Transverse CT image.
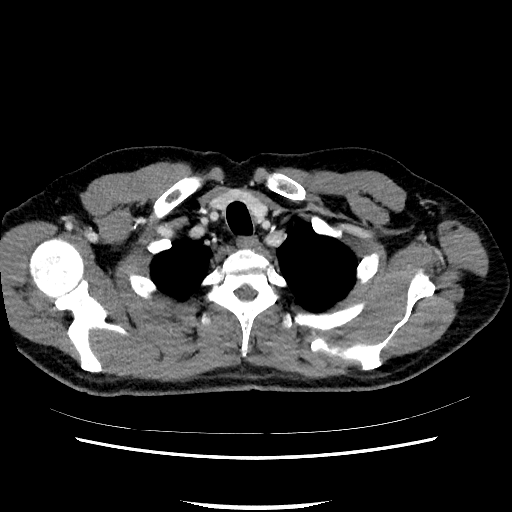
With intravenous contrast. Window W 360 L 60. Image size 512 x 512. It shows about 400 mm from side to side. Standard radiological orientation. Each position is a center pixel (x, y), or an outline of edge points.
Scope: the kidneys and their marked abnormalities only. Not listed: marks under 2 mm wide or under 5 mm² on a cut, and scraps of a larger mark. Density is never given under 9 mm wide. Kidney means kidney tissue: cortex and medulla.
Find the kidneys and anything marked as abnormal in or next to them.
This slice is roughly 25 cm above the level of the kidneys and shows no kidney.